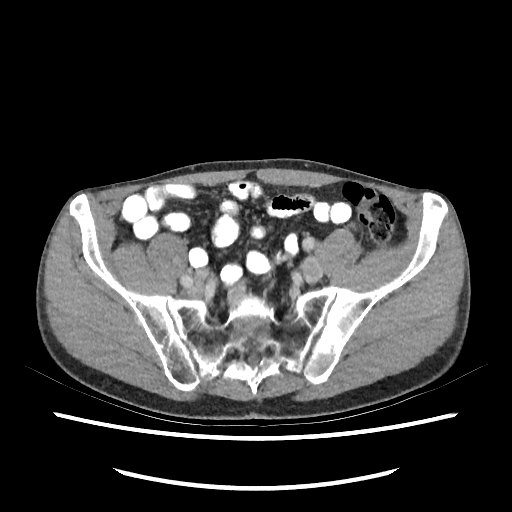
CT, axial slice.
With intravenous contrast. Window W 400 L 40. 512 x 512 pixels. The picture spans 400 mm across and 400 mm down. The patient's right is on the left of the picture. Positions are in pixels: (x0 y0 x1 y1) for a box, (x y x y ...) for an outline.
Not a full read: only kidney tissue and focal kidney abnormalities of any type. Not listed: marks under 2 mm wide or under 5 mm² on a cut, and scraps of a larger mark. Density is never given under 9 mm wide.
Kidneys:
The slice lies below the level of the kidneys, by roughly 11 cm; no kidney tissue is cut.